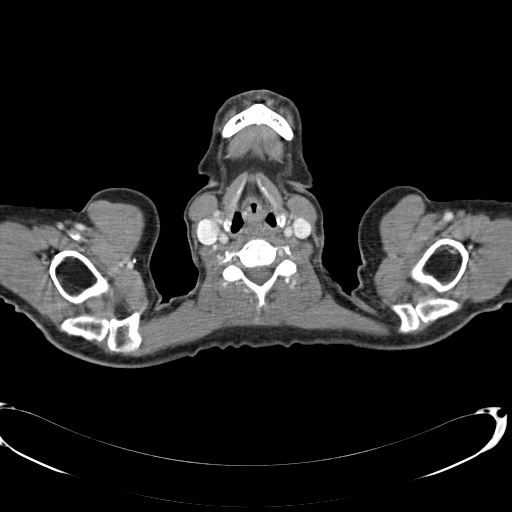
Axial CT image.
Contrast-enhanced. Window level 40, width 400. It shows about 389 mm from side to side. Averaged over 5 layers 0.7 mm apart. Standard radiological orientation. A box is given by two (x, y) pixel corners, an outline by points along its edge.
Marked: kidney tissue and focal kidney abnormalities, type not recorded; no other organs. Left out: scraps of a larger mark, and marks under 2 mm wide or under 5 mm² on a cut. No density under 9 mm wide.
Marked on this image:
This slice is about 31 cm above the level of the kidney and shows no kidney.